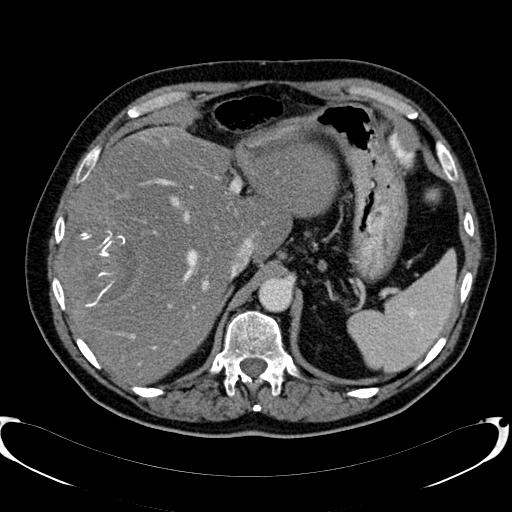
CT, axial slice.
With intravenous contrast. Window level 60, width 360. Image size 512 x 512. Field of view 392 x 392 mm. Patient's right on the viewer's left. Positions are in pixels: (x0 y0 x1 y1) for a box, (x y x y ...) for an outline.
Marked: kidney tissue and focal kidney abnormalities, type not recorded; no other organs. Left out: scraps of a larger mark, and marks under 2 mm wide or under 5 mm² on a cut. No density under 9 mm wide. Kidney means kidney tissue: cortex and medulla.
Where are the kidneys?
This slice is less than 3 cm above the level of the kidneys and shows no kidney.
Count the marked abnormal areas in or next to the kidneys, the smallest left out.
None.